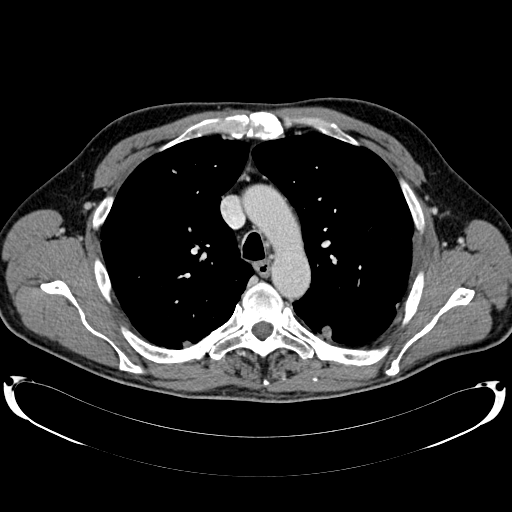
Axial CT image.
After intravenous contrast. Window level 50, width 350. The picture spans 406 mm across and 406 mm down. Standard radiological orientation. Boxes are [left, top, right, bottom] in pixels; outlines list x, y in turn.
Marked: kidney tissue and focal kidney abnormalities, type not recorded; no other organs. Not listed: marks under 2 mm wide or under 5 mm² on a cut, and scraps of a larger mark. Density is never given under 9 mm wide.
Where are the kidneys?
The slice lies above the level of the kidneys, by roughly 21 cm; no kidney tissue is cut.
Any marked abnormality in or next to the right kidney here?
No.
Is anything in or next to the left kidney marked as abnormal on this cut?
No.